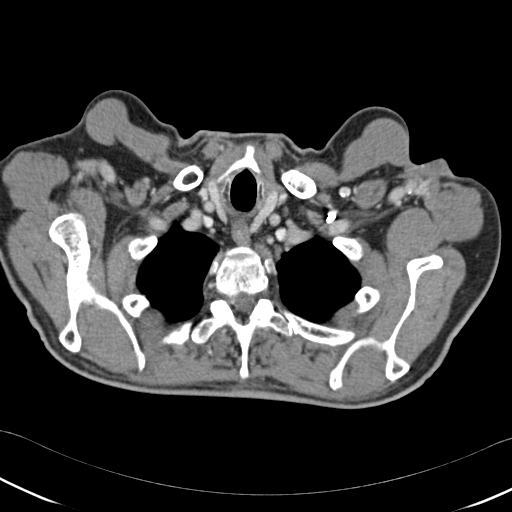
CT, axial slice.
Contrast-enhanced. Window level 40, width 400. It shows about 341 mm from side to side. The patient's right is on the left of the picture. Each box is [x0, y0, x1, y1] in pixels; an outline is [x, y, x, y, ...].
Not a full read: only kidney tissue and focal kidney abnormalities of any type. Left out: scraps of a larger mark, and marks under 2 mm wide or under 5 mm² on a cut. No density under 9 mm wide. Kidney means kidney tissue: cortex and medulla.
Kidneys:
This slice is roughly 24 cm above the level of the kidneys and shows no kidney.